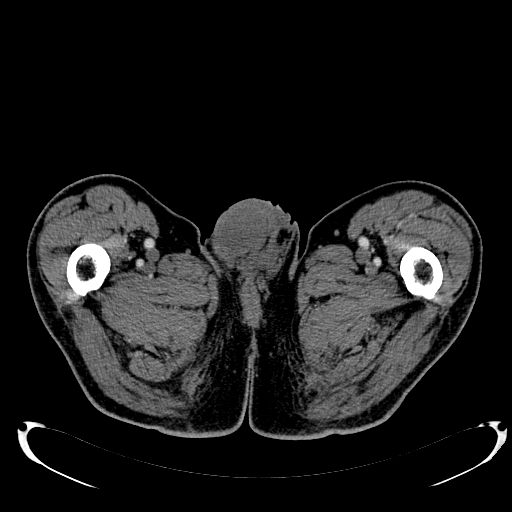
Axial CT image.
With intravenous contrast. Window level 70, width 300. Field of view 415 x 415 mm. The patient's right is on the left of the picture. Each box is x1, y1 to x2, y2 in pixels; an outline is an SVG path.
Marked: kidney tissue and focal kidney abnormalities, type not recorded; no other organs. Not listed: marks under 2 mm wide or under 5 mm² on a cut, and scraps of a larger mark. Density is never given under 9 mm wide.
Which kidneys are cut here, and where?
No kidney is on this slice, which lies roughly 25 cm below the level of the kidneys.
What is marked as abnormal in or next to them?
None.